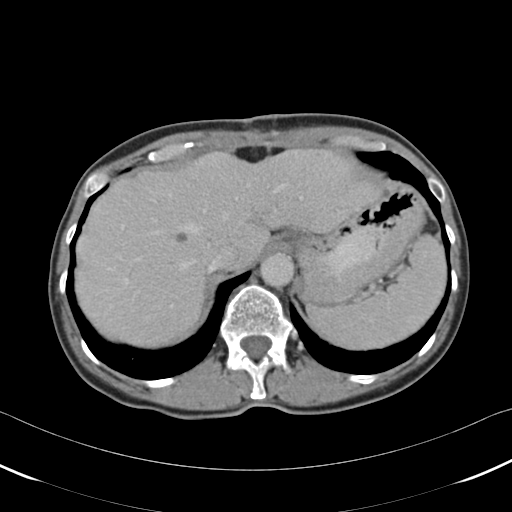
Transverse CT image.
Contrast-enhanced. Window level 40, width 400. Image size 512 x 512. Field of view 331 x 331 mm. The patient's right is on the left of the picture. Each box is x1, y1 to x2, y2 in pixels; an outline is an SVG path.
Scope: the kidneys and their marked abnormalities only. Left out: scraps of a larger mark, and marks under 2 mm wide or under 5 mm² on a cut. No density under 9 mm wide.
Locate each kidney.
The slice lies above the level of the kidneys, by less than 3 cm; no kidney tissue is cut.
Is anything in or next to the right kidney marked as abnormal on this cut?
No.
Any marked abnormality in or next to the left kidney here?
No.